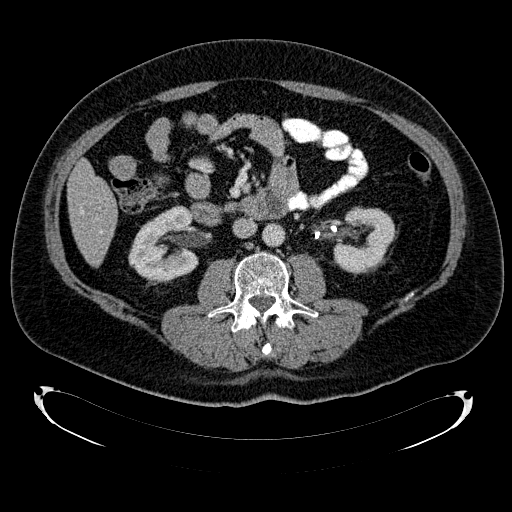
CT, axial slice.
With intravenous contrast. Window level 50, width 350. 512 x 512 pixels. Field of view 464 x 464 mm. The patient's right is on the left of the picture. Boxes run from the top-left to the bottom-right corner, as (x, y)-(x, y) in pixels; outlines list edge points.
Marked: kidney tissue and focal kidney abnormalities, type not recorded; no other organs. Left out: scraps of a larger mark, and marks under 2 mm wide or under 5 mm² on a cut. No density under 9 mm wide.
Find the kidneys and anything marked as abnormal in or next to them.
Right kidney tissue: outline (176, 207) (186, 208) (191, 212) (191, 223) (182, 231) (174, 232) (171, 230) (168, 233) (166, 233) (158, 243) (158, 246) (167, 246) (168, 252) (165, 255) (166, 258) (173, 256) (174, 254) (186, 249) (197, 256) (198, 263) (190, 272) (184, 276) (178, 277) (171, 281) (155, 281) (142, 276) (130, 264) (130, 253) (133, 247) (133, 241) (143, 226) (146, 225) (156, 216) (161, 215) (168, 210), cut through its interpolar region. Left kidney tissue: outline (369, 207) (381, 210) (392, 218) (396, 227) (395, 238) (390, 243) (382, 260) (377, 265) (359, 271) (348, 271) (342, 268) (337, 263) (333, 254) (334, 248) (336, 245) (339, 244) (349, 245) (351, 247) (357, 248) (365, 247) (367, 245) (366, 238) (372, 234) (373, 228) (369, 225) (366, 226) (357, 222) (348, 222) (346, 221) (346, 215) (354, 209) (362, 209).
No focal lesion is recorded in either kidney on this cut.